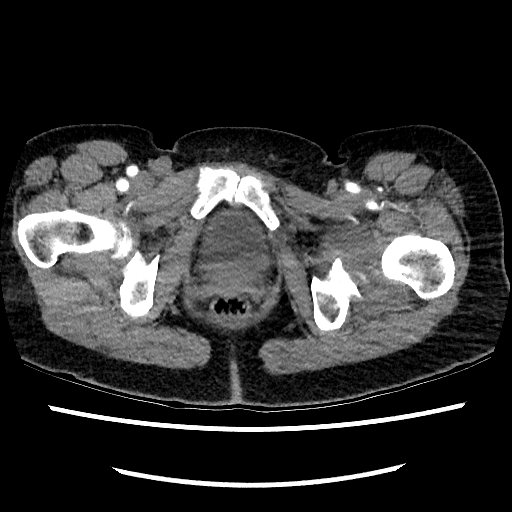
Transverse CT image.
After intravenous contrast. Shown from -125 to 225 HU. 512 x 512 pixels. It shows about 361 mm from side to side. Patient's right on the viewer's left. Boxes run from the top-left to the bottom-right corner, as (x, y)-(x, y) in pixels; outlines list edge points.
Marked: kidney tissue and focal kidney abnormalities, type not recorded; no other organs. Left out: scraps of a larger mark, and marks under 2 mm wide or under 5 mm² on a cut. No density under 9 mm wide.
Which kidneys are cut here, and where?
The slice lies below the level of the kidneys, by about 16 cm; no kidney tissue is cut.
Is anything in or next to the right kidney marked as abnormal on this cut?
No.
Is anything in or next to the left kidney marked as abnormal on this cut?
No.